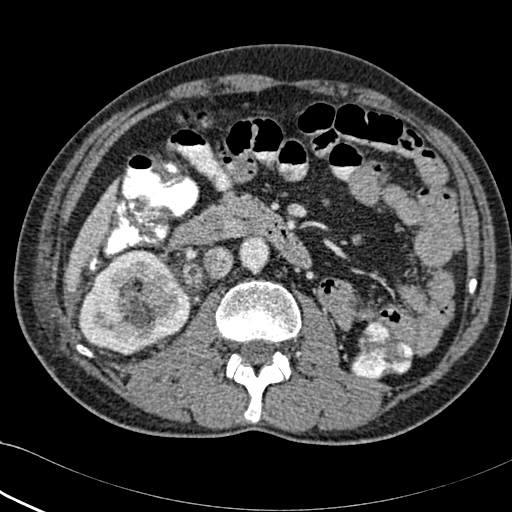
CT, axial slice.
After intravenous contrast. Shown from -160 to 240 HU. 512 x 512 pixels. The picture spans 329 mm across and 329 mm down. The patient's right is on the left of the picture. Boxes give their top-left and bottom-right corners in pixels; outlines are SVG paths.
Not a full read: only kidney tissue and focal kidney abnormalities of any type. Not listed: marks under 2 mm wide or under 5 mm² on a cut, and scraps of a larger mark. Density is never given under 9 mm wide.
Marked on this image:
The right renal parenchyma is at x1=78 y1=248 x2=191 y2=354, at the level of its lower pole. The left renal fossa holds no kidney.
[{"finding": "lesion", "kidney": "right", "site": "medial part", "size": "26 x 19 mm", "density": "mean about 70 HU, lower than the kidney tissue beside it (about 130 HU)", "location": "outline M146 284H155L154 285L155 286L162 288L168 293L175 294L179 298V305L173 315L169 319H157L156 318V315L153 312V306L151 305L152 300L149 297L144 295L141 290L142 289L141 288Z"}]